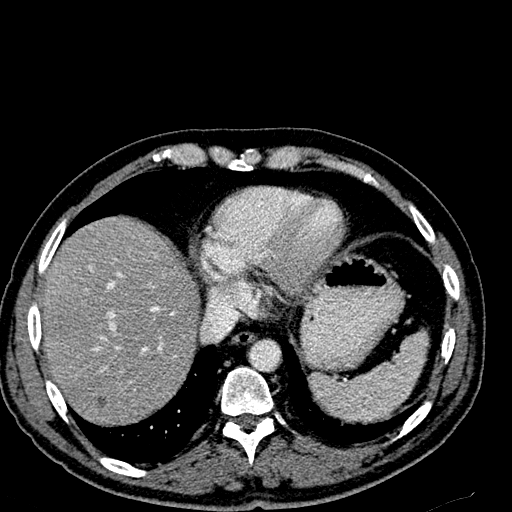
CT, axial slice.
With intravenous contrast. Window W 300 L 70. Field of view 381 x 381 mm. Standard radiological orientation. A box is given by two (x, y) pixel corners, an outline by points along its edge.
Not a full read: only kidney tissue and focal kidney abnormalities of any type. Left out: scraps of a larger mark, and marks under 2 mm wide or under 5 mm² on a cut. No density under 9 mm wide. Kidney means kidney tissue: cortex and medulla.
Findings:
The slice lies above the level of the kidneys, by roughly 6 cm; no kidney tissue is cut.